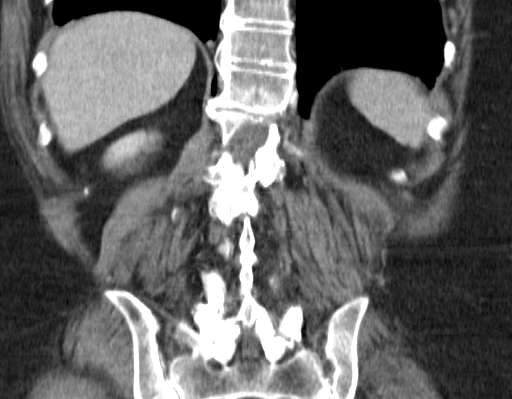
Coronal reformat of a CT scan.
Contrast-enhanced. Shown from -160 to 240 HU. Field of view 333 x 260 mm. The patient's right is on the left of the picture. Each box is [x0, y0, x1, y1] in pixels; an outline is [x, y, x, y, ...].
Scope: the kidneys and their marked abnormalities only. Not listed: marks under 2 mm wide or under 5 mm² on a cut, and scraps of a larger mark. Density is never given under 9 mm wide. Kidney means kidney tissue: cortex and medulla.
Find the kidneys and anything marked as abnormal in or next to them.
Right kidney tissue: outline [134, 133, 143, 133, 148, 136, 154, 136, 155, 141, 130, 162, 126, 162, 120, 166, 114, 167, 107, 166, 106, 154, 111, 145, 119, 139]. No left kidney on this image.
No focal abnormality is marked in the right kidney on this image.